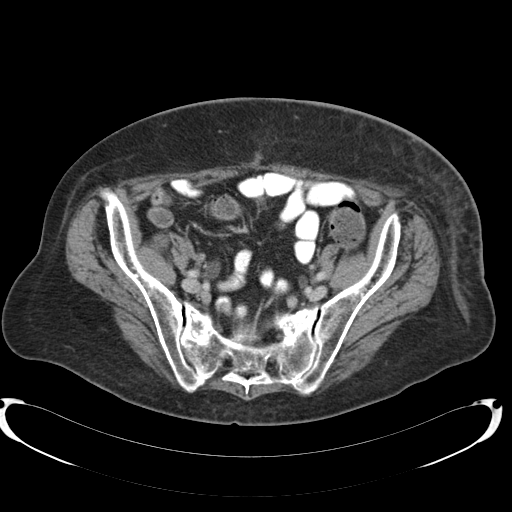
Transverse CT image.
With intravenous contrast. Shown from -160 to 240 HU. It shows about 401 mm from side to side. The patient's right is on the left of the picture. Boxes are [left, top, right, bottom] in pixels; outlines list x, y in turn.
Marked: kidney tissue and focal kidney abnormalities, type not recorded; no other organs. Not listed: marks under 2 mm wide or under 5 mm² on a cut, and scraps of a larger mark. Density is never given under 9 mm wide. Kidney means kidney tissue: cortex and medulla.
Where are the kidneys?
No kidney is on this slice, which lies about 7 cm below the level of the kidneys.
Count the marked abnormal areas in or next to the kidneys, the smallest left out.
None.